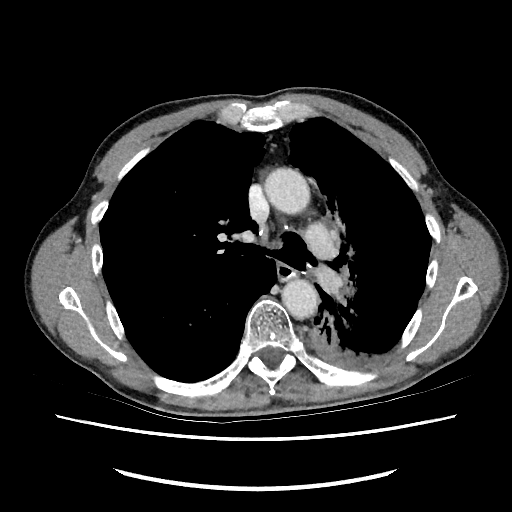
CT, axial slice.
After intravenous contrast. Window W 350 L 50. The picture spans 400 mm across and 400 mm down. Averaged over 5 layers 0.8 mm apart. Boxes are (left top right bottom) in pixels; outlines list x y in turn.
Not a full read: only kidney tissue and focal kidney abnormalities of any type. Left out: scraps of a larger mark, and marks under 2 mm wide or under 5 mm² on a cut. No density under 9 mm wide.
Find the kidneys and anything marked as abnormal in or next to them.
The slice lies above the level of the kidneys, by about 17 cm; no kidney tissue is cut.